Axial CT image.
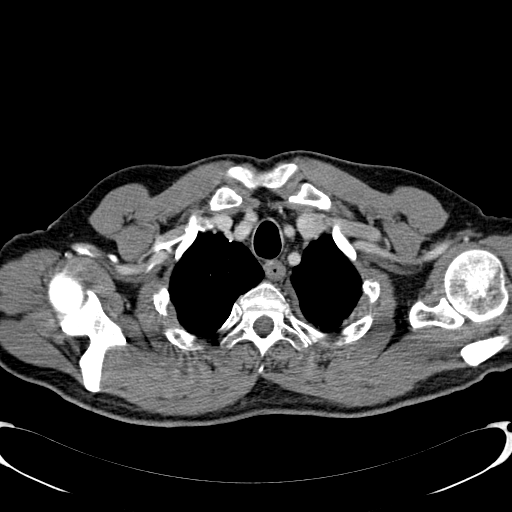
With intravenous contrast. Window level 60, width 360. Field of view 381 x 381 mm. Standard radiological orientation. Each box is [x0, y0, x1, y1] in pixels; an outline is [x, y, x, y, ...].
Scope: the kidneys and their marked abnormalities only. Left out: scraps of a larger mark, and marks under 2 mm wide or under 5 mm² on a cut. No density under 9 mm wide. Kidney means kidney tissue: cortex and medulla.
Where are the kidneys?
This slice is about 26 cm above the level of the kidneys and shows no kidney.
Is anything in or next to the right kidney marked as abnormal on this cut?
No.
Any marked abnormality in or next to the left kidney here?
No.